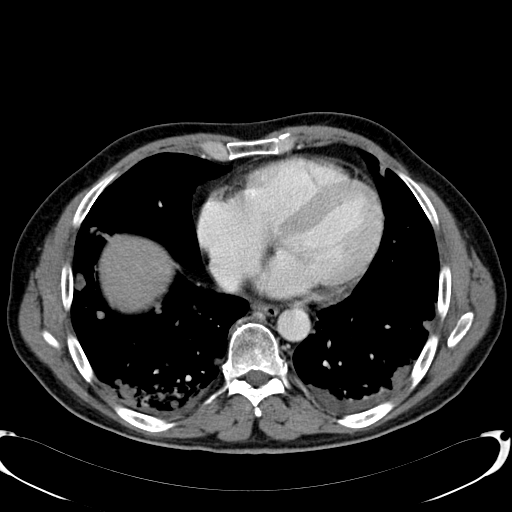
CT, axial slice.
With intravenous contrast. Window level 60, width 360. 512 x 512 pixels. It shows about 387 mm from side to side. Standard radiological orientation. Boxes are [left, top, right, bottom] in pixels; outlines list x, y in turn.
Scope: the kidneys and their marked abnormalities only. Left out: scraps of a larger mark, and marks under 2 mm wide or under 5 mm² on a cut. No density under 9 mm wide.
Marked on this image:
The slice lies above the level of the kidney, by about 8 cm; no kidney tissue is cut.